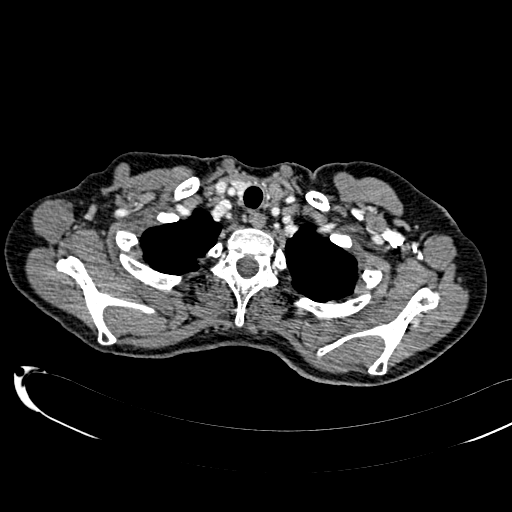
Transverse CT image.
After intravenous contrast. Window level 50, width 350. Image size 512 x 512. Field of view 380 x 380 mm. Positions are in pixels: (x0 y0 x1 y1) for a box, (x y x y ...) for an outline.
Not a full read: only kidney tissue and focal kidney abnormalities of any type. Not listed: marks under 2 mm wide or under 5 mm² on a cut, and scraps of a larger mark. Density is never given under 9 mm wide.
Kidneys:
This slice is about 23 cm above the level of the kidneys and shows no kidney.